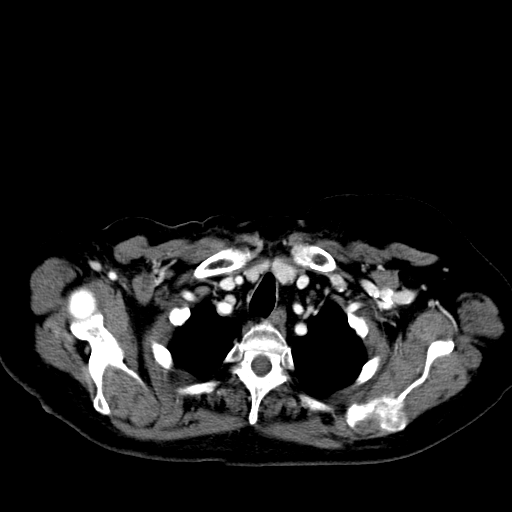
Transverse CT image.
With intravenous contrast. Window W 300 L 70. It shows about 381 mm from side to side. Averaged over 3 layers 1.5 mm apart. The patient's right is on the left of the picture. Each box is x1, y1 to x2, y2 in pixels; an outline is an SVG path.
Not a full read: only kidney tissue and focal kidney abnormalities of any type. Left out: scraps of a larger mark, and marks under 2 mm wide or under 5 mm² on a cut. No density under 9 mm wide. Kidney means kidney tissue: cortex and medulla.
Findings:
No kidney is on this slice, which lies about 19 cm above the level of the kidneys.